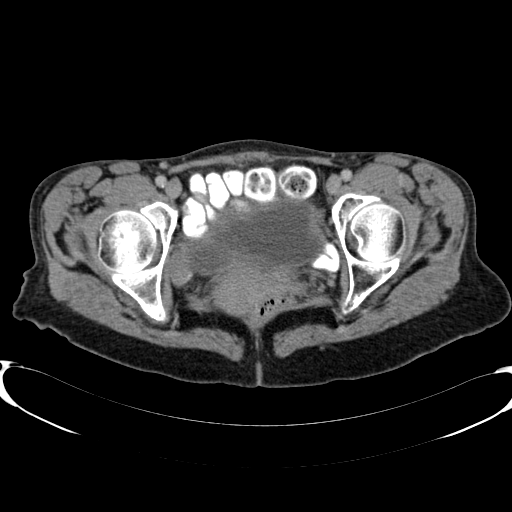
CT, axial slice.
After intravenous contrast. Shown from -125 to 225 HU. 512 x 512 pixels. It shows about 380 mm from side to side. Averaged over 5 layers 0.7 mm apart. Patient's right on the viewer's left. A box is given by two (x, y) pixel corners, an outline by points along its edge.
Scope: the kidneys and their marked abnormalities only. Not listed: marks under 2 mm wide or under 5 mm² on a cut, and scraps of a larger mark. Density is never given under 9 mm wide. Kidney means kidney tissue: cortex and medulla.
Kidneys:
No kidney is on this slice, which lies roughly 14 cm below the level of the kidneys.